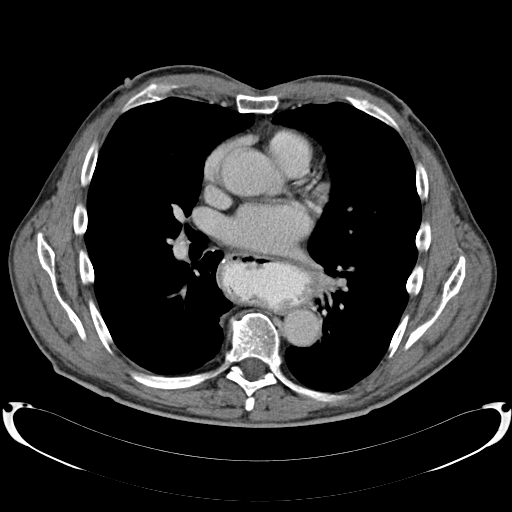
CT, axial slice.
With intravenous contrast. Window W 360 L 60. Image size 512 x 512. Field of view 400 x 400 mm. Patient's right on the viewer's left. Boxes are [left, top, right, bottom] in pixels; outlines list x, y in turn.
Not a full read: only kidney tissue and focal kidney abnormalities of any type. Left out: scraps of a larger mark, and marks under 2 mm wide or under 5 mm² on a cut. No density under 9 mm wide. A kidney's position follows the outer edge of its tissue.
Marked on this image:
This slice is roughly 7 cm above the level of the kidneys and shows no kidney.